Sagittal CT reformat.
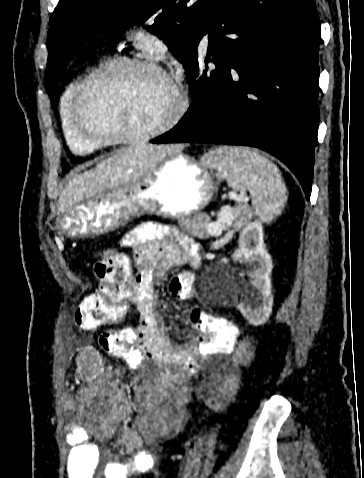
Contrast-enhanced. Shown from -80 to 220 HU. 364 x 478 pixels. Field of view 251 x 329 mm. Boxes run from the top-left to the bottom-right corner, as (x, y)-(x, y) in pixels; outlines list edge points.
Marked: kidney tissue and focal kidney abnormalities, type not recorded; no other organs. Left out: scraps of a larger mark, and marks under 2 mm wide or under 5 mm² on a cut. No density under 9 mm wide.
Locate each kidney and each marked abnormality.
Left kidney tissue: (231, 221)-(275, 328).
The left kidney shows no marked abnormality here.